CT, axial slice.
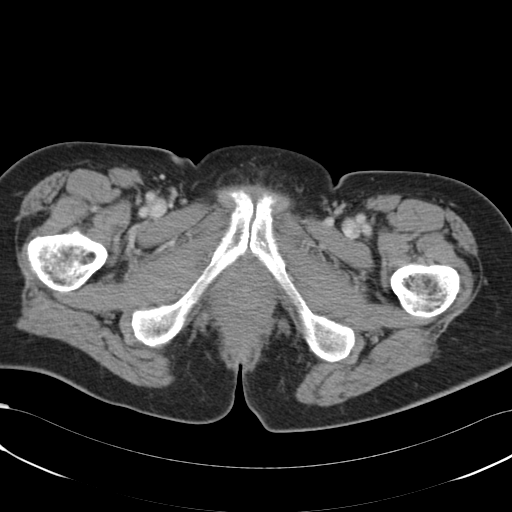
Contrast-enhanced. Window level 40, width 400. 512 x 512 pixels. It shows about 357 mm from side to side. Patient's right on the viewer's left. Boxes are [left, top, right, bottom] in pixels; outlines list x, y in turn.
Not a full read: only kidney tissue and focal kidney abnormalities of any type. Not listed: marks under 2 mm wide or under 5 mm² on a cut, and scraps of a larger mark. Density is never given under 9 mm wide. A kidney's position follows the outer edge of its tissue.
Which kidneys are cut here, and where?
The slice lies below the level of the kidneys, by roughly 17 cm; no kidney tissue is cut.
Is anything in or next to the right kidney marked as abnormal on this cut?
No.
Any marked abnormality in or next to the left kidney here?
No.